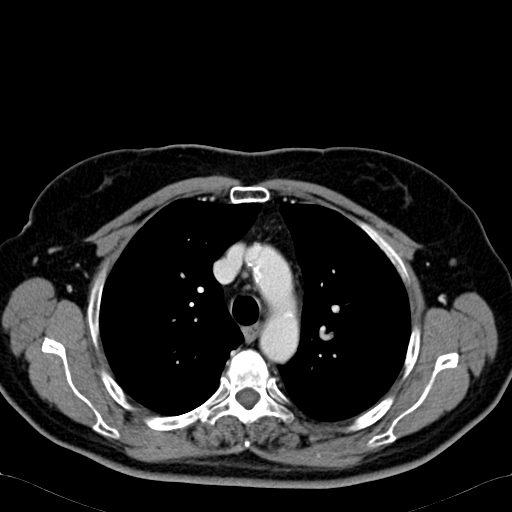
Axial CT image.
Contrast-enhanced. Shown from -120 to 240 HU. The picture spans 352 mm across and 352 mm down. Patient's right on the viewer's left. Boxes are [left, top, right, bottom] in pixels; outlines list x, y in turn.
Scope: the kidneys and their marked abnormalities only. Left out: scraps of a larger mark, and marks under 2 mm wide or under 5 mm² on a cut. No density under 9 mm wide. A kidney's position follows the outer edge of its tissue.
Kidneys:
This slice is about 19 cm above the level of the kidney and shows no kidney.